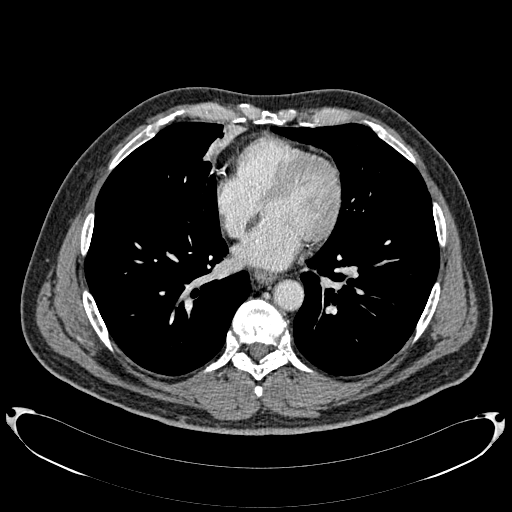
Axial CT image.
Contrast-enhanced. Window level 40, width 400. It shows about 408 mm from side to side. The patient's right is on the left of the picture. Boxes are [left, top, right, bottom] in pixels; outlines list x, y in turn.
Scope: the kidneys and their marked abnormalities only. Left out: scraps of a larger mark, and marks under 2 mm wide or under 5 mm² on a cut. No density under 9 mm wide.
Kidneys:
No kidney is on this slice, which lies roughly 13 cm above the level of the kidneys.